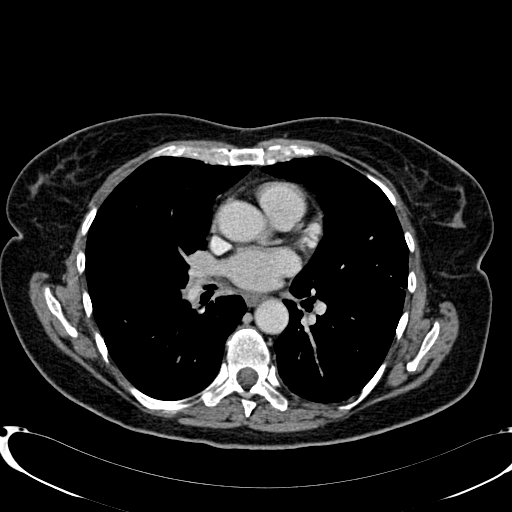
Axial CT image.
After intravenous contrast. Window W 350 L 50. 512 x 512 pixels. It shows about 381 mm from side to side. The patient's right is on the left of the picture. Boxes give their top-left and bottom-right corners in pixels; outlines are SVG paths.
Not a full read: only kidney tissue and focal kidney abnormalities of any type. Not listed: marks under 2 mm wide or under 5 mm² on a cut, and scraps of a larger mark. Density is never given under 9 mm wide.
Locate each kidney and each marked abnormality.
The slice lies above the level of the kidneys, by roughly 12 cm; no kidney tissue is cut.